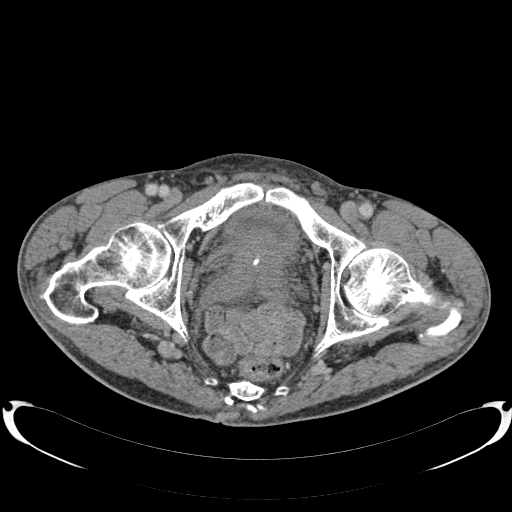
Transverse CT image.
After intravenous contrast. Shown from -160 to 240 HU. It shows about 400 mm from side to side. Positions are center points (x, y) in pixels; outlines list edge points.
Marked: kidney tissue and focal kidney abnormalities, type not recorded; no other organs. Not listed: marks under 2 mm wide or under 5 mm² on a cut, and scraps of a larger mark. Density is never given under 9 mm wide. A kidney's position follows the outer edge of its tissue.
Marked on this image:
No kidney is on this slice, which lies about 15 cm below the level of the kidneys.